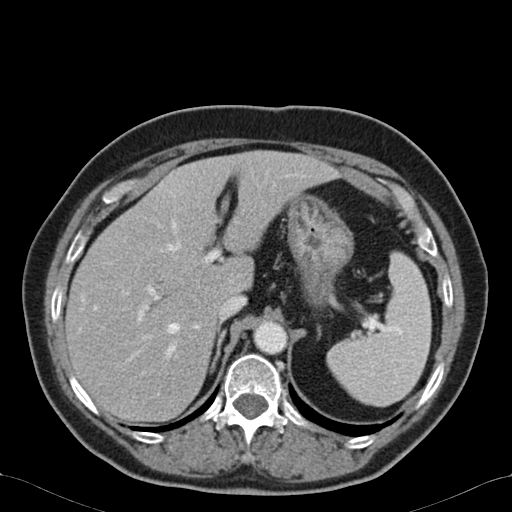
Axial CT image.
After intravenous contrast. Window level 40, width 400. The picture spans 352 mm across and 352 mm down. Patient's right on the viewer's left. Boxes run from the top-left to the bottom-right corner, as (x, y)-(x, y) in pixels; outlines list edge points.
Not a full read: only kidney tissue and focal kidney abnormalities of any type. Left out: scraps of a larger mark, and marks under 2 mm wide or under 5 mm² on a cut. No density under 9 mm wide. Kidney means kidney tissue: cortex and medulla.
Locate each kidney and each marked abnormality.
This slice is less than 3 cm above the level of the kidney and shows no kidney.